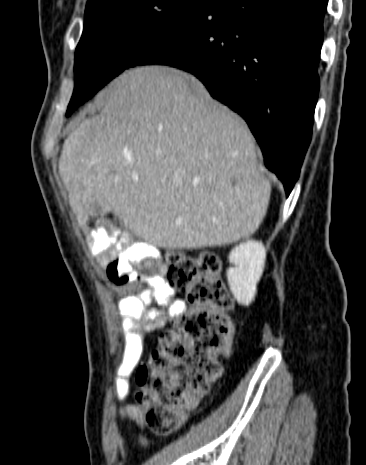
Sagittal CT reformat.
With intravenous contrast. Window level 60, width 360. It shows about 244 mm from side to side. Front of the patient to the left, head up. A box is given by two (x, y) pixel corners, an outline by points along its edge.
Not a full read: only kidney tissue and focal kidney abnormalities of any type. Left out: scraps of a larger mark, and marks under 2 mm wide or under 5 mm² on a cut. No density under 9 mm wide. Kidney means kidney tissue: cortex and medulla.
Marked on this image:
The right renal parenchyma is at (226, 241)-(267, 303).
The right kidney shows no marked focal lesion here.